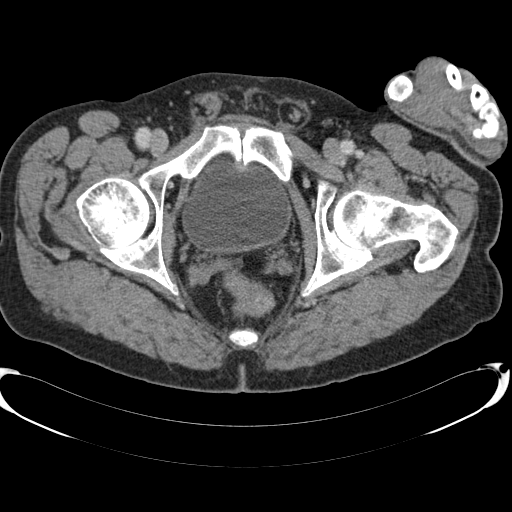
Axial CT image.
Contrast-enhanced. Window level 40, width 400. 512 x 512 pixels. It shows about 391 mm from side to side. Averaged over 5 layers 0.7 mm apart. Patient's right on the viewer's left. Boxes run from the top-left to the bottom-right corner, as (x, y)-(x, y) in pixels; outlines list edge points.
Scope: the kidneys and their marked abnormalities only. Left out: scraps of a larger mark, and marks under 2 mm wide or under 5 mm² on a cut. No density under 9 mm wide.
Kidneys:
The slice lies below the level of the kidneys, by roughly 18 cm; no kidney tissue is cut.